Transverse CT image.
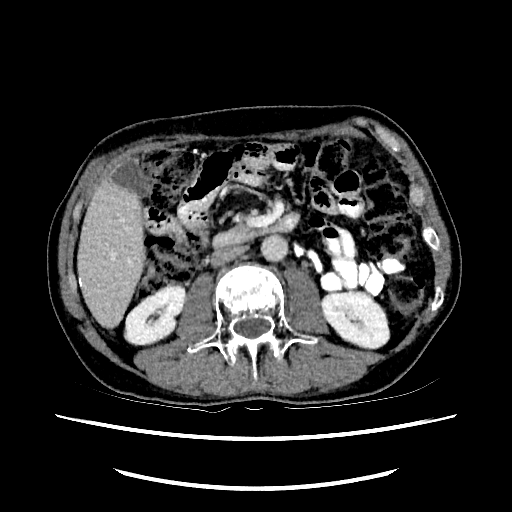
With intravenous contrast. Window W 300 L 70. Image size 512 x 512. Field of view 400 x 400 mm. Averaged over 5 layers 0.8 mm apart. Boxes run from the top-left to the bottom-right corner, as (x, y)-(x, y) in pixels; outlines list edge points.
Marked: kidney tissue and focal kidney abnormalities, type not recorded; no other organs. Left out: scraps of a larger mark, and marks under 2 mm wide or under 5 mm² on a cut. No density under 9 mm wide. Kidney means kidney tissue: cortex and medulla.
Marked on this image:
Right kidney tissue: (123, 285)-(187, 347), cut through its lower third. Left kidney tissue: (320, 290)-(392, 351); the slice crosses its lower third.
No focal abnormality is marked in either kidney on this image.